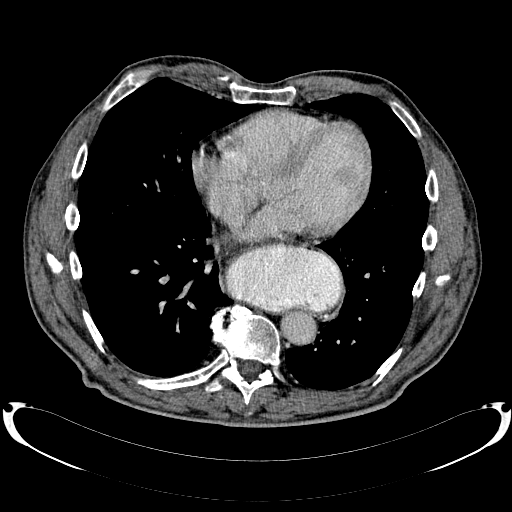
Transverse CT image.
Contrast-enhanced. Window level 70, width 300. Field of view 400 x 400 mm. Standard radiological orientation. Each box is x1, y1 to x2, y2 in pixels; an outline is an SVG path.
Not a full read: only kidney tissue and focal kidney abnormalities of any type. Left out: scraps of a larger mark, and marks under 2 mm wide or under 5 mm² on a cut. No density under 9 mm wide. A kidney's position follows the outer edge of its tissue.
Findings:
No kidney is on this slice, which lies roughly 4 cm above the level of the kidneys.